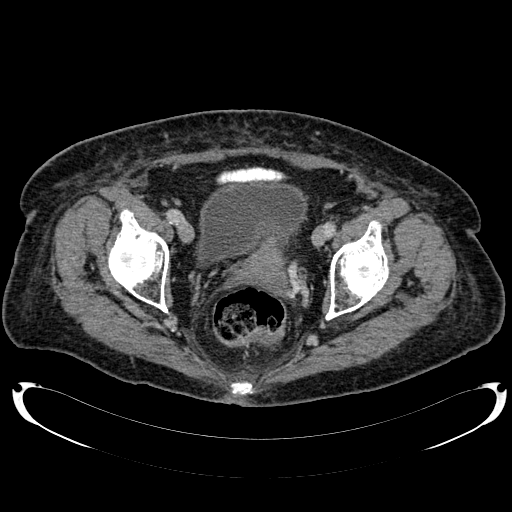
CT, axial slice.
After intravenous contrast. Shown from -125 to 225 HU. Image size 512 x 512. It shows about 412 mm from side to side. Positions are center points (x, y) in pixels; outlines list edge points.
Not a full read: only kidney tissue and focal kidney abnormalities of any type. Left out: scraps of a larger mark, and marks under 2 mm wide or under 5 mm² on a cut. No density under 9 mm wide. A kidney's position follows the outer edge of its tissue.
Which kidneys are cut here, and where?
No kidney is on this slice, which lies roughly 13 cm below the level of the kidneys.
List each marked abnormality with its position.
None.